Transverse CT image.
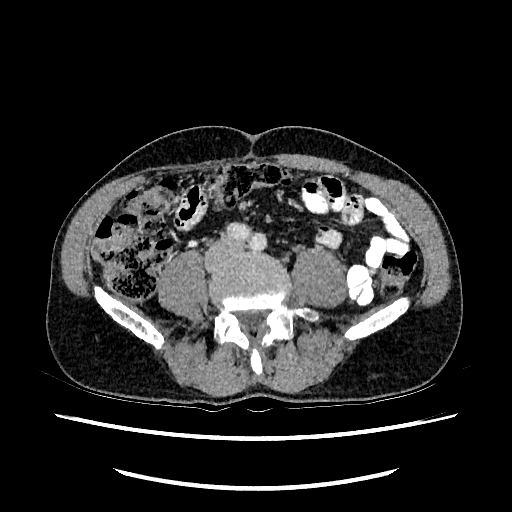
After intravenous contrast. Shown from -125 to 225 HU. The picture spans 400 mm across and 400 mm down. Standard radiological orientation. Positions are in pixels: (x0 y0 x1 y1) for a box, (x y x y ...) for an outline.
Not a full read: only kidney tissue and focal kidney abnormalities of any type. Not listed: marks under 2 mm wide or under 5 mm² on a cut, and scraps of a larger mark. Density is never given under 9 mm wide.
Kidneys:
No kidney is on this slice, which lies about 4 cm below the level of the kidneys.